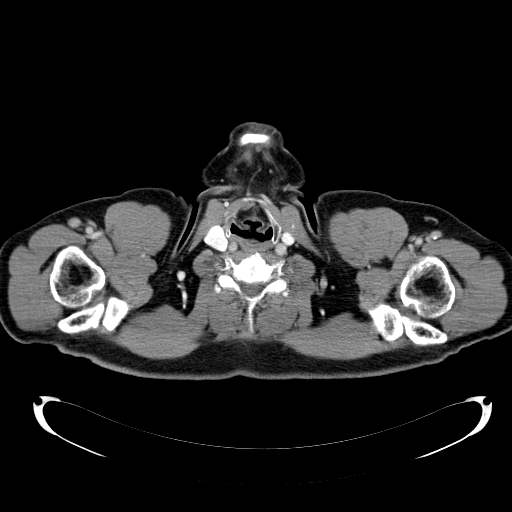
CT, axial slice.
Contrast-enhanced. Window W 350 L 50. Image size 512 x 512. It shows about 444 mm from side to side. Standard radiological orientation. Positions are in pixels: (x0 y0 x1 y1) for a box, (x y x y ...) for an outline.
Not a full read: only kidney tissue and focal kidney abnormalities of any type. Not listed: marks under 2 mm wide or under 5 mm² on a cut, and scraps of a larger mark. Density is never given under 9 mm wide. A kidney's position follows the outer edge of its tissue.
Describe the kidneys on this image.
The slice lies above the level of the kidneys, by about 32 cm; no kidney tissue is cut.